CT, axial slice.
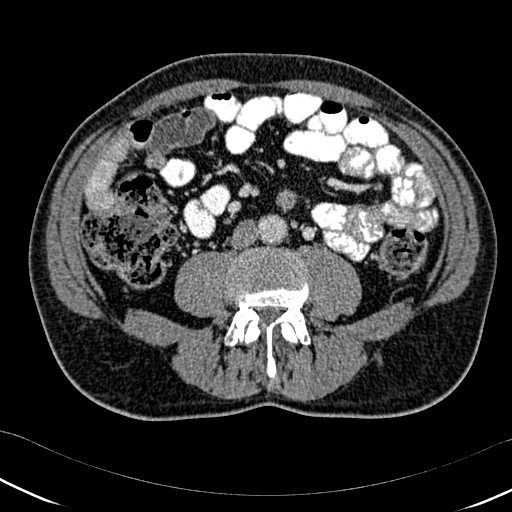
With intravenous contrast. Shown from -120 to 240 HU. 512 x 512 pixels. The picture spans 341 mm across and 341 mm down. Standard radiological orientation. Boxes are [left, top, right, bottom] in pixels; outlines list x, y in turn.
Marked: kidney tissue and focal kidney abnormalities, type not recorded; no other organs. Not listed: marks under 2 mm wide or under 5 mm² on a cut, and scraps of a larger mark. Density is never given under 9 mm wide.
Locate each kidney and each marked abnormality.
No kidney is on this slice, which lies less than 3 cm below the level of the kidneys.